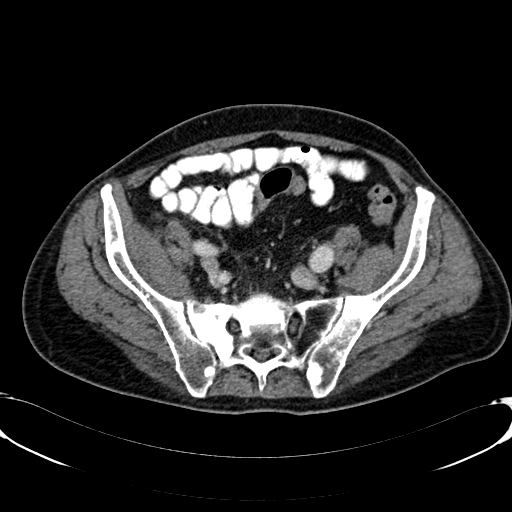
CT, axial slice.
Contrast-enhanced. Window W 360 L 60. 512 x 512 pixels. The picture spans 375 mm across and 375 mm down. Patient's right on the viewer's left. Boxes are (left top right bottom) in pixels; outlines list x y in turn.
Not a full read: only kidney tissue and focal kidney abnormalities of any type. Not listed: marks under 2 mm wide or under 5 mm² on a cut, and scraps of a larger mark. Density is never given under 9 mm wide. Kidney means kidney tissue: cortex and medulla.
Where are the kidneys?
The slice lies below the level of the kidneys, by roughly 9 cm; no kidney tissue is cut.
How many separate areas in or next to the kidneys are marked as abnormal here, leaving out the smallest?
None.